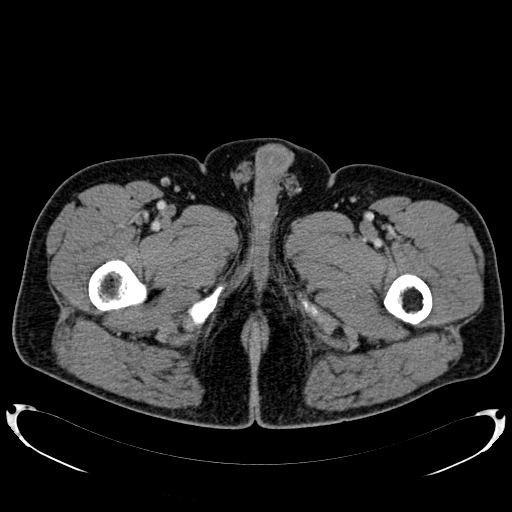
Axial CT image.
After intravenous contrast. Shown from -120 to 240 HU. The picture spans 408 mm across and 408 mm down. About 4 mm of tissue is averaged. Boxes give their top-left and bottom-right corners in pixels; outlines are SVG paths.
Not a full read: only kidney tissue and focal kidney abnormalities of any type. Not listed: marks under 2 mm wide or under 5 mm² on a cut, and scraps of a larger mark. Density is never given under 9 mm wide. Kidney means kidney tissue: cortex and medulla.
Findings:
The slice lies below the level of the kidneys, by roughly 21 cm; no kidney tissue is cut.